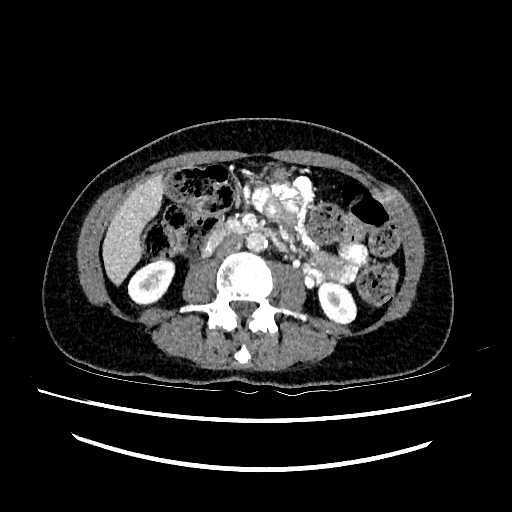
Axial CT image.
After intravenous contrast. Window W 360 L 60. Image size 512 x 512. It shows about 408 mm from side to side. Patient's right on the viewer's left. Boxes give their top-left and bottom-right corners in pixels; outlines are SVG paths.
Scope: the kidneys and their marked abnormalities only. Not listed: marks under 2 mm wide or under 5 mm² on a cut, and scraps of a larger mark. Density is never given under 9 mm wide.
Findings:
Right kidney tissue: outline M157 261H169L175 265L176 267L170 285L164 295L155 302L146 305L139 304L133 300L129 295V283L132 277L139 270L144 268L148 264Z, at the level of its lower pole. Left kidney tissue: outline M329 283L337 284L343 287L351 294L357 308V315L355 319L351 322L337 323L330 319L324 311L321 304L319 290L323 284Z, cut through its lower pole.
No focal lesion is recorded in either kidney on this cut.